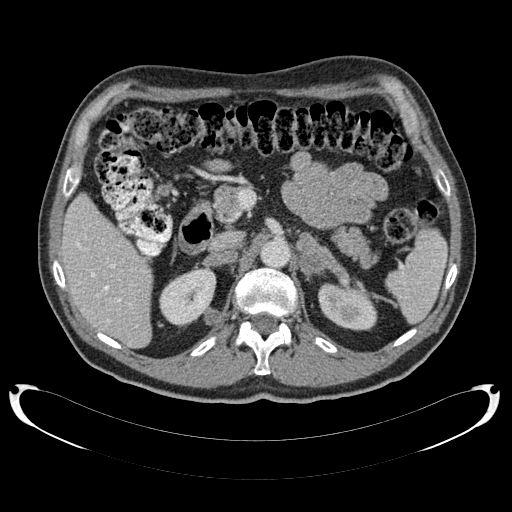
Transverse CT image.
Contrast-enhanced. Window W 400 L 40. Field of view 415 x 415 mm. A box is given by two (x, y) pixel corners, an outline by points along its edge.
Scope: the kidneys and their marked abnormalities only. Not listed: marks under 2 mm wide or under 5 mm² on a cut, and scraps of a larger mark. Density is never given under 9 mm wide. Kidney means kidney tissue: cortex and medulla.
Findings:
Right kidney tissue: outline (196, 270) (207, 270) (214, 273) (216, 277) (216, 287) (213, 293) (212, 300) (210, 305) (199, 317) (190, 322) (187, 322) (186, 325) (177, 325) (170, 321) (161, 311) (160, 295) (172, 281) (182, 275), at the level of its upper pole. Left kidney tissue: outline (324, 285) (336, 286) (339, 289) (344, 290) (352, 289) (363, 292) (368, 297) (375, 311) (376, 320) (373, 326) (367, 330) (350, 329) (338, 326) (336, 323) (329, 320) (322, 312) (319, 300) (319, 292) (322, 286); the slice crosses its upper pole.
No focal lesion is recorded in either kidney on this cut.